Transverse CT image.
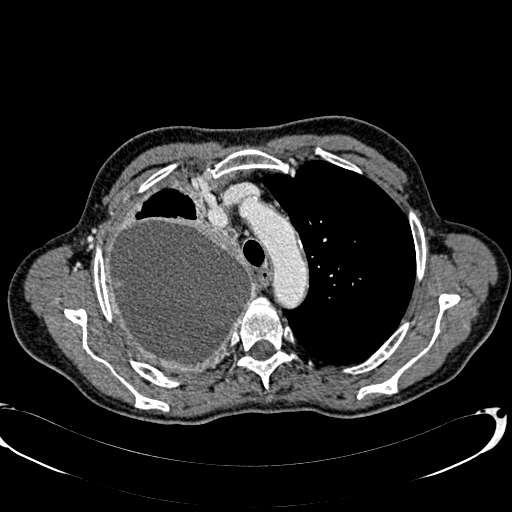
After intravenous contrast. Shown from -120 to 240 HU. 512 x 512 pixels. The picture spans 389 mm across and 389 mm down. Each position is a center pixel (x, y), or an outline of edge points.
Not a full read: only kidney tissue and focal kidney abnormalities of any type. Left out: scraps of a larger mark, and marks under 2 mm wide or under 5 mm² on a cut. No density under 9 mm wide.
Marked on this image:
This slice is about 21 cm above the level of the kidney and shows no kidney.